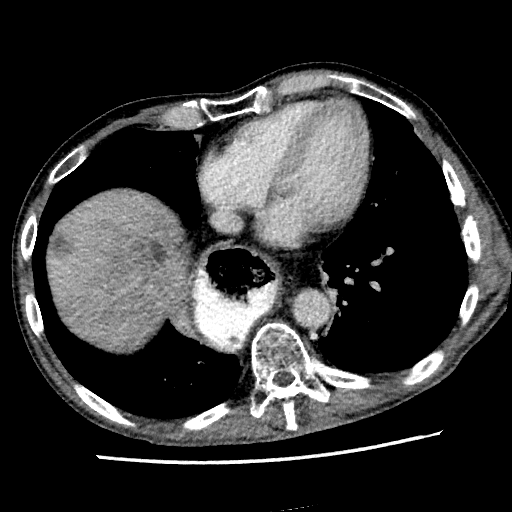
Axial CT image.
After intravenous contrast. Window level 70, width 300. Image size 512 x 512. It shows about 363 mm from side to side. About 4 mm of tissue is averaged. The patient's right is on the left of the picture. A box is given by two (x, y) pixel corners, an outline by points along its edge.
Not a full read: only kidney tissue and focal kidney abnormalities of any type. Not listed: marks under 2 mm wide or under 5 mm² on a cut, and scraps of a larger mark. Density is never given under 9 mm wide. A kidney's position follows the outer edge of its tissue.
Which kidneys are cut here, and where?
The slice lies above the level of the kidneys, by about 4 cm; no kidney tissue is cut.
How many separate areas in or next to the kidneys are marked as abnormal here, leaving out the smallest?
None.